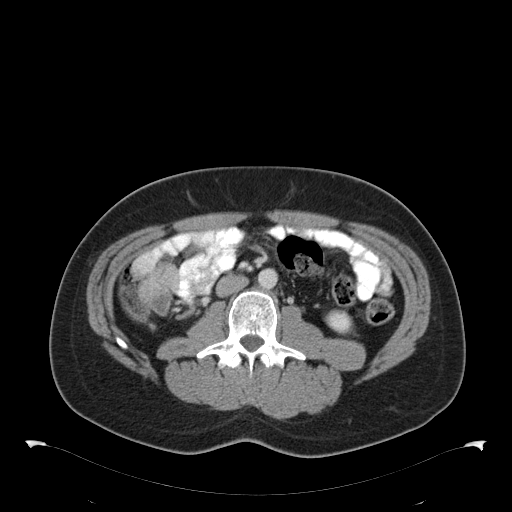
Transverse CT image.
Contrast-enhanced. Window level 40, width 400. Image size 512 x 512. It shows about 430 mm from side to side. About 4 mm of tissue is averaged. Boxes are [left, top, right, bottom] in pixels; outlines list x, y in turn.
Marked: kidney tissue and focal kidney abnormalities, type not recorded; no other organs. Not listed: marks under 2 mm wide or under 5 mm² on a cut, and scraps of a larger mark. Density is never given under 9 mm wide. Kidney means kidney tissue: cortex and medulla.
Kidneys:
The right kidney is not seen on this cut. The left renal parenchyma is at [323, 309, 354, 335], cut through its lower pole.
No lesion is recorded in the left kidney on this cut.